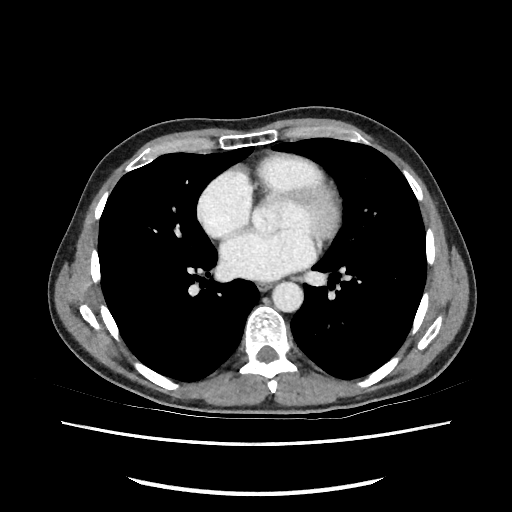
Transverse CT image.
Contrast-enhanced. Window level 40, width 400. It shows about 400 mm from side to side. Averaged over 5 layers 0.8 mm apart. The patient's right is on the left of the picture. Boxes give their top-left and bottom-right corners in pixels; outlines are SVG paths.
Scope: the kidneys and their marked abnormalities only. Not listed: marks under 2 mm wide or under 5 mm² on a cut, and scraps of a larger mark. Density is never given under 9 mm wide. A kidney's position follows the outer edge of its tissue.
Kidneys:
No kidney is on this slice, which lies about 12 cm above the level of the kidneys.